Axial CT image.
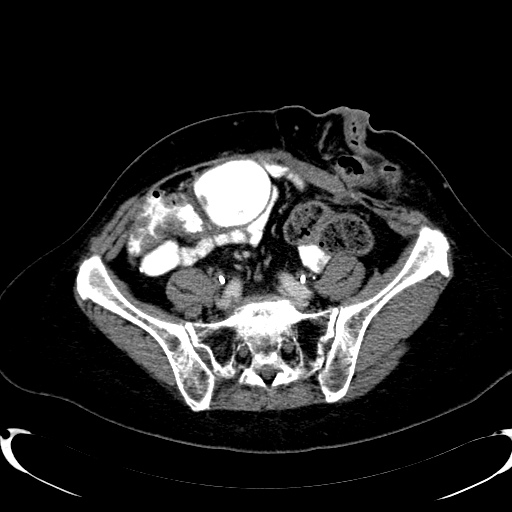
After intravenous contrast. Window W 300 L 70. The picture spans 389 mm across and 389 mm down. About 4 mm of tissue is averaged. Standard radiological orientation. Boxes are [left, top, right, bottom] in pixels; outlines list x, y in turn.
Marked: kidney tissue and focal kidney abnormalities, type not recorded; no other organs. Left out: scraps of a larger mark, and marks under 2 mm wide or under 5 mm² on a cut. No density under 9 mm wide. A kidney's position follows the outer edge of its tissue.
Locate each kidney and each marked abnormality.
The slice lies below the level of the kidneys, by roughly 8 cm; no kidney tissue is cut.